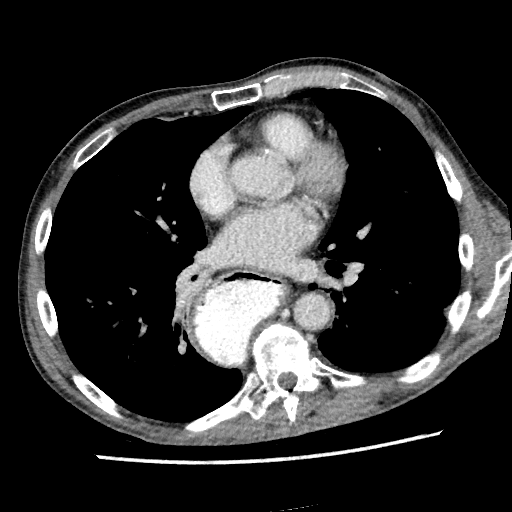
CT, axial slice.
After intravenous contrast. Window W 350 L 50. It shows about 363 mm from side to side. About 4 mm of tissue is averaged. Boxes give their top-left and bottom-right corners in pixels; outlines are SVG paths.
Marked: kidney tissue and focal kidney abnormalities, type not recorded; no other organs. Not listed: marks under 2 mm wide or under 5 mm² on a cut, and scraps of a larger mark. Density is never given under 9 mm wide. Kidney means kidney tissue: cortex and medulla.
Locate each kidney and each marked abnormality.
This slice is roughly 7 cm above the level of the kidneys and shows no kidney.